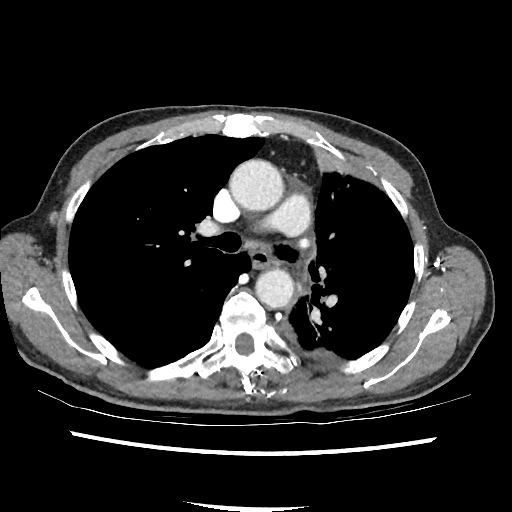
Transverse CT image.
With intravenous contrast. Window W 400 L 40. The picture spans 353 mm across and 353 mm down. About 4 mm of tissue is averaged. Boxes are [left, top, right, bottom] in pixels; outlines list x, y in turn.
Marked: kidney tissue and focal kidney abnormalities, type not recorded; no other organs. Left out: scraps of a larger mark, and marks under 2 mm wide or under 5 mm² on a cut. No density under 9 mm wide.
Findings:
This slice is about 15 cm above the level of the kidneys and shows no kidney.